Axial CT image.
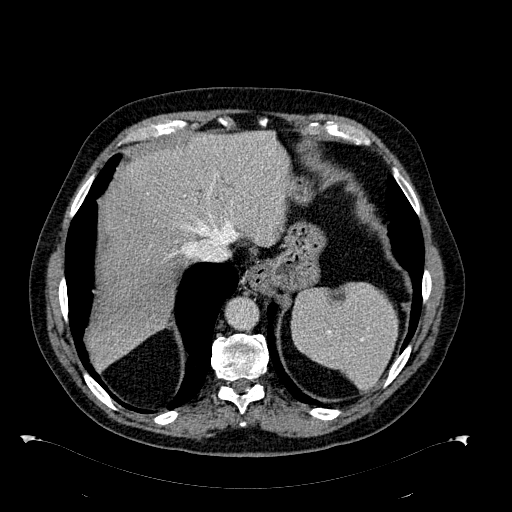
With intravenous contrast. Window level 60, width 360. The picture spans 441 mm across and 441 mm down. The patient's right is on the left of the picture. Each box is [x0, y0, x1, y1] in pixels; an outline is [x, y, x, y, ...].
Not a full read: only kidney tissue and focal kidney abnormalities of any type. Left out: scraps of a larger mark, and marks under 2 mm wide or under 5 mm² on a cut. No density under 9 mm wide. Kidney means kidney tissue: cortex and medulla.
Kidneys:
No kidney is on this slice, which lies roughly 3 cm above the level of the kidneys.